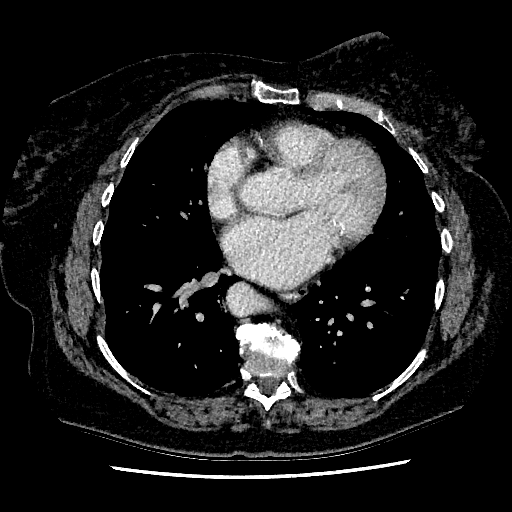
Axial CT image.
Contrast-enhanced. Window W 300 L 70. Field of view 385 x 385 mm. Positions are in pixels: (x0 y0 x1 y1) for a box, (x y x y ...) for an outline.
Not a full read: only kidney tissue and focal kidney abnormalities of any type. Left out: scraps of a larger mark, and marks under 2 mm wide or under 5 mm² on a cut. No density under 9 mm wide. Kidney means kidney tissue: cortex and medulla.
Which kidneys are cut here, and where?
This slice is roughly 5 cm above the level of the kidneys and shows no kidney.
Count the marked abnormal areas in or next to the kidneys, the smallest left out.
None.